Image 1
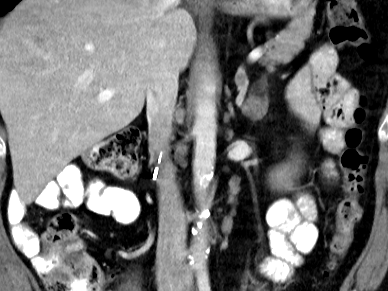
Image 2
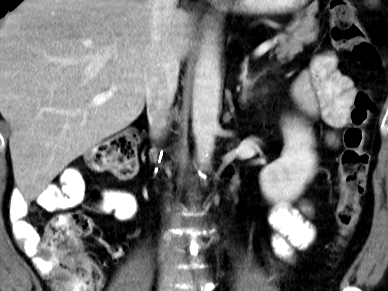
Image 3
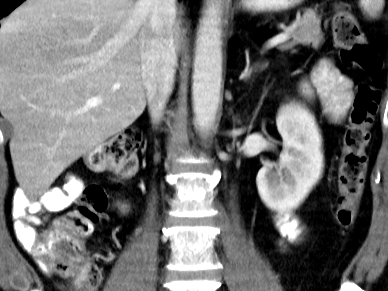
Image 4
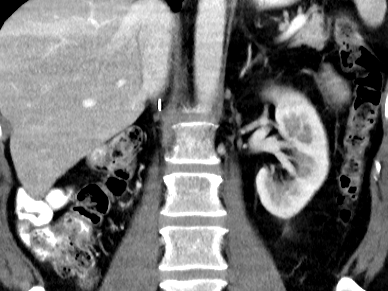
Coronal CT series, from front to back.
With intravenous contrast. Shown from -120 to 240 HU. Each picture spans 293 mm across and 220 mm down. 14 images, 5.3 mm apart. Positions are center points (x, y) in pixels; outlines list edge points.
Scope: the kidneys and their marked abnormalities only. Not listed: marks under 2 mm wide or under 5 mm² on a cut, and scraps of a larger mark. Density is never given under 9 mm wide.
The left kidney comes into view on image 1. On image 4, left kidney center (292, 153). Images 1 to 4: no lesion recorded.
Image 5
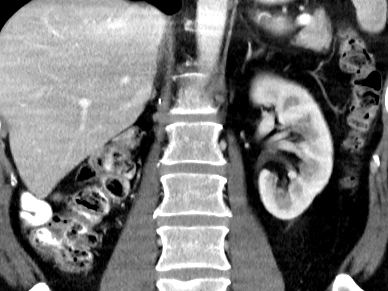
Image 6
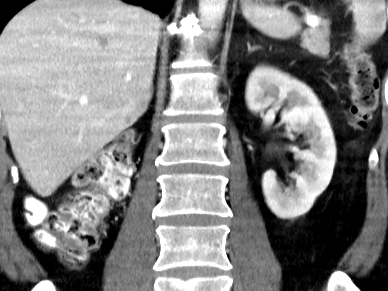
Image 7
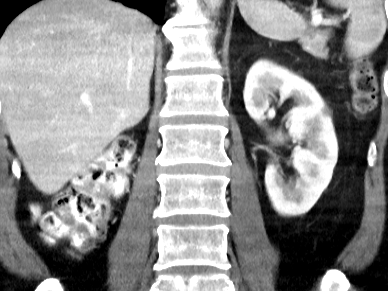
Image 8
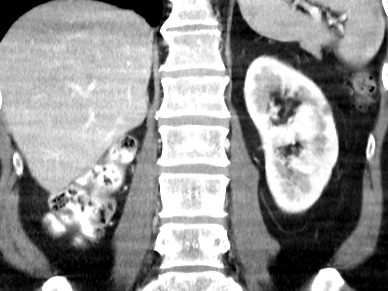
Image 5: left kidney center (291, 148). The left kidney has a lesion of 12 x 10 mm, lateral part, at the junction of the middle third and upper third, seen from image 7 to 8; on image 7 it is at center (327, 111); about 90 HU inside, darker than the nearby kidney tissue (about 230 HU).
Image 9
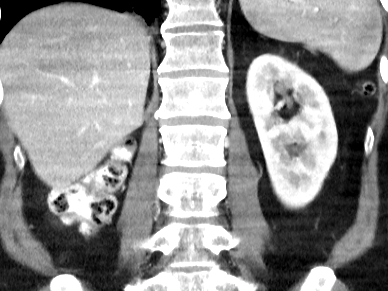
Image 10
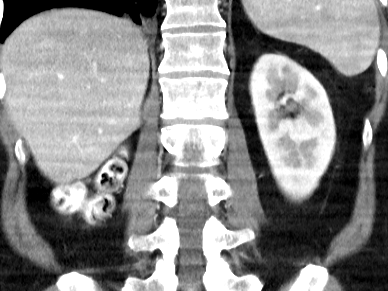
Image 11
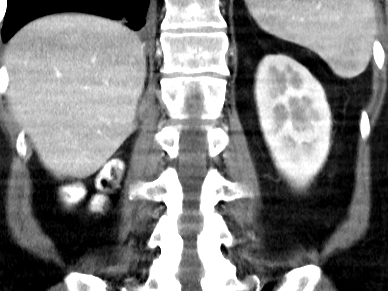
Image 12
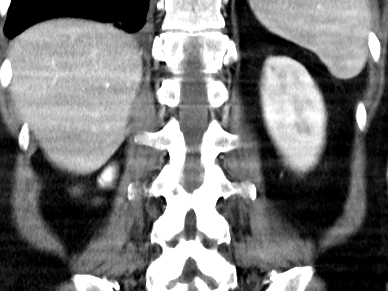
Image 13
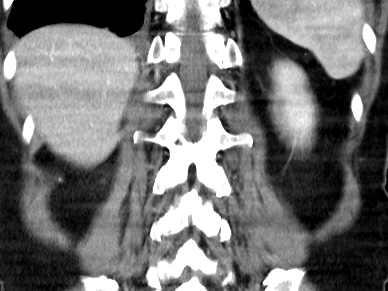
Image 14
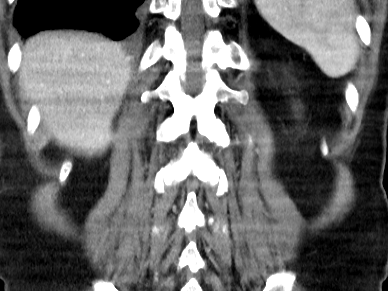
On image 10, left kidney center (292, 126). The left kidney ends on image 13.
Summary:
The right renal fossa holds no kidney.
The left kidney measures about 13 cm from pole to pole (tissue volume about 230 mL), with one marked lesion.